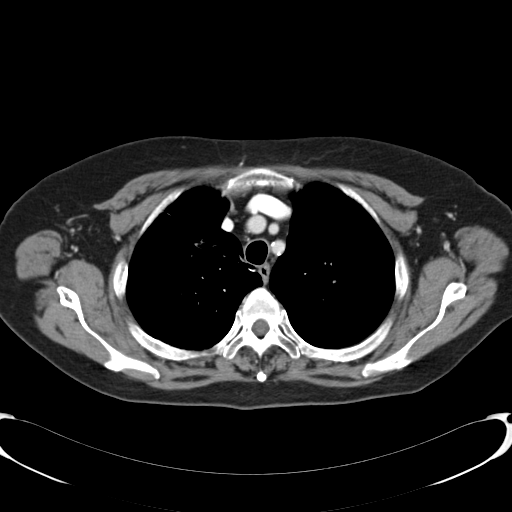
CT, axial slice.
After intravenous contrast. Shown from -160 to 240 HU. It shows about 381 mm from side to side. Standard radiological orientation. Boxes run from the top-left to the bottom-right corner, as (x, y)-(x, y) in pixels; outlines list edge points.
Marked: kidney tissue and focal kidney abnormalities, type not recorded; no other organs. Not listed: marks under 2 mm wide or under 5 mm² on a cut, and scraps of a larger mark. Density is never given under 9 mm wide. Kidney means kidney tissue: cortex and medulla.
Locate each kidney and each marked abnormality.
This slice is roughly 21 cm above the level of the kidney and shows no kidney.